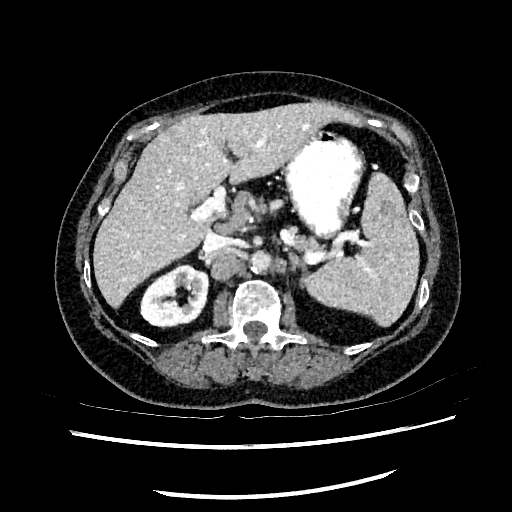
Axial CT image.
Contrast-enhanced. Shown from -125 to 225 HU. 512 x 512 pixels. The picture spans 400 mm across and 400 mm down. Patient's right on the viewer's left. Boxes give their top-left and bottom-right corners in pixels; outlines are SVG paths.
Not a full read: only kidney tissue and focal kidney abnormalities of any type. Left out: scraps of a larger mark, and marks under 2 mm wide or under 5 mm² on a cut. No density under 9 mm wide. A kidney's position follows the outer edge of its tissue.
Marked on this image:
Right kidney tissue: x1=139 y1=264 x2=210 y2=329. No left kidney on this image.
No focal abnormality is marked in the right kidney on this image.